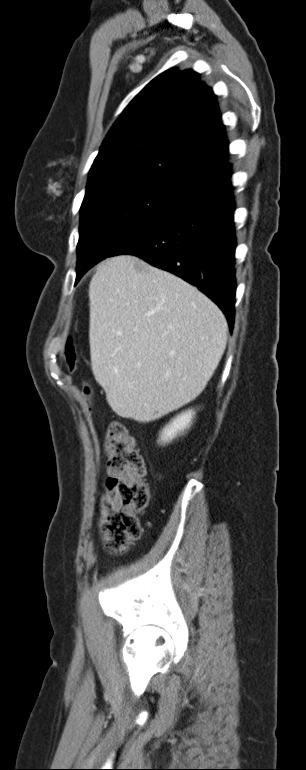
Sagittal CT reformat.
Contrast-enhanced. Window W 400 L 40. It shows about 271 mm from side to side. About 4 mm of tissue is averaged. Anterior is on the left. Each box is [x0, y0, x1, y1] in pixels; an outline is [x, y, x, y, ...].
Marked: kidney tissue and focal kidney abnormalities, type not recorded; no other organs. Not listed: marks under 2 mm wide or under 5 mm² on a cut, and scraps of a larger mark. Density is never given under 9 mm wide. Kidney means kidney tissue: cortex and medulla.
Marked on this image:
The right renal parenchyma is at [158, 409, 196, 445].
No focal abnormality is marked in the right kidney on this image.